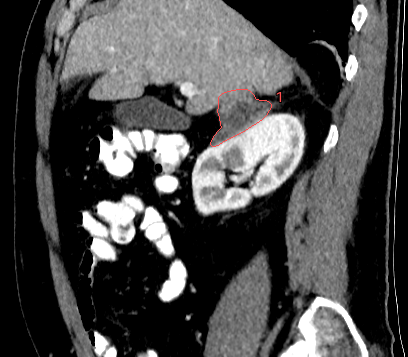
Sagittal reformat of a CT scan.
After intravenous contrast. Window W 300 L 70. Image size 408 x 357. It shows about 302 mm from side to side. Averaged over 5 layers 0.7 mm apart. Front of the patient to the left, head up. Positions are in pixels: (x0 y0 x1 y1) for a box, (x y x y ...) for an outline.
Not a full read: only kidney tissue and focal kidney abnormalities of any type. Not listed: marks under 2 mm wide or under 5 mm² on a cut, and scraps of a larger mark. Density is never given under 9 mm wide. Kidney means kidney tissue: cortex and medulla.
Right kidney tissue: outline (278 113 290 114 298 119 302 124 306 135 303 154 299 164 292 175 278 189 268 195 254 197 242 209 235 211 218 212 210 216 201 215 196 209 192 189 192 172 197 158 208 147 213 147 216 144 235 135 262 118).
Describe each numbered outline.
1. Mass next to the right kidney, 52 x 31 mm, probably adrenal; mean about 50 HU, hypodense to the adjacent parenchyma (180 HU).